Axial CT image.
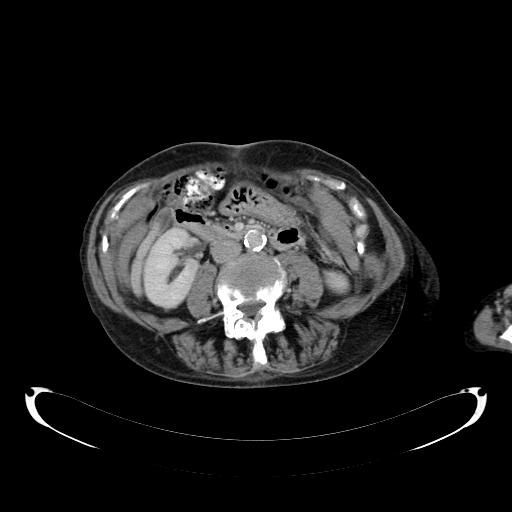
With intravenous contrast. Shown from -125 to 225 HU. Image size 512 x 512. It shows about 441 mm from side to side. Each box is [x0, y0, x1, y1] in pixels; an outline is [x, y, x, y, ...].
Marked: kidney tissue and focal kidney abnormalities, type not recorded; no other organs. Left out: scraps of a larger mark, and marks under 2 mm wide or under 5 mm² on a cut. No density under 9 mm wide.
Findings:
The right renal parenchyma is at [142, 226, 200, 311]. The left renal parenchyma is at [320, 267, 352, 295], cut through its lower third.
No focal abnormality is marked in either kidney on this image.